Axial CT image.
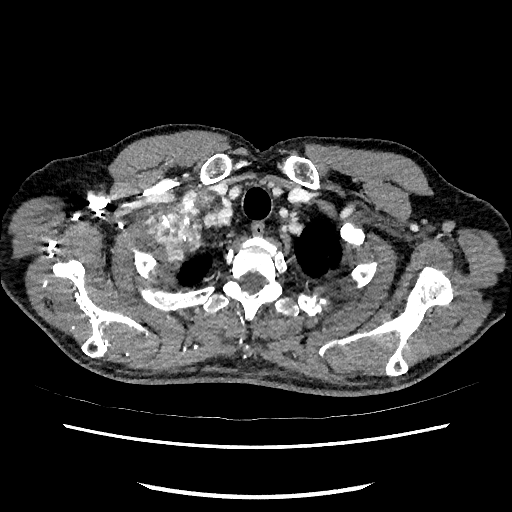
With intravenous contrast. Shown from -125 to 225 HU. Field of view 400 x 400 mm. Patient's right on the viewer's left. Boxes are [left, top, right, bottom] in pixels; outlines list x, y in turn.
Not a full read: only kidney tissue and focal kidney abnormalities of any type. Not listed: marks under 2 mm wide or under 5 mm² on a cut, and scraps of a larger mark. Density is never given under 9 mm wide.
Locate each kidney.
This slice is about 23 cm above the level of the kidneys and shows no kidney.
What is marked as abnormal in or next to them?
None.